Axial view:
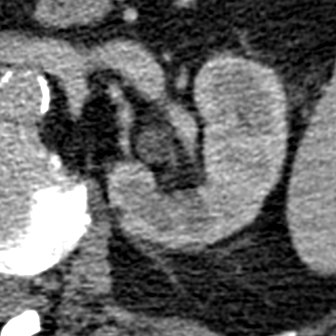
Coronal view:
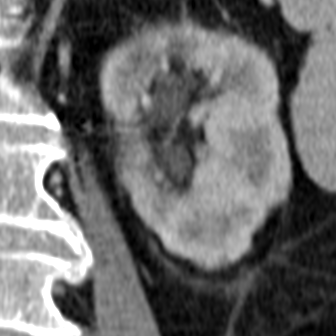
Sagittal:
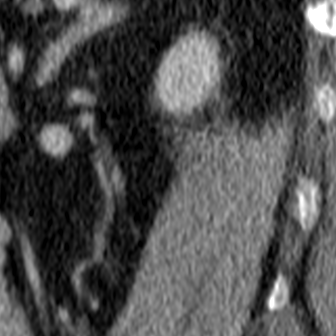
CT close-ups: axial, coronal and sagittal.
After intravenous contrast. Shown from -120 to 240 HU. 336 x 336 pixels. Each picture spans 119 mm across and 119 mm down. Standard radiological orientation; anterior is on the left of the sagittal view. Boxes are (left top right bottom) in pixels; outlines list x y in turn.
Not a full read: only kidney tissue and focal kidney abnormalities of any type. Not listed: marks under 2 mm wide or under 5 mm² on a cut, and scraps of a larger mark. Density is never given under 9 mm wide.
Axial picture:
Left kidney (105 52 291 250); the slice crosses its interpolar region.
The left kidney has a focal abnormality of 6 x 6 mm, medial part, at (100 155 118 174). 5 x 4 mm focal abnormality of the left kidney, posteromedial part, at (111 204 125 222).
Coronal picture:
Left kidney tissue: outline (178 24 204 24 213 30 242 38 257 48 272 62 278 77 279 113 282 127 288 139 290 151 292 178 290 186 284 190 286 194 283 200 272 212 266 222 251 236 251 244 238 262 231 262 227 256 222 256 221 266 212 270 203 270 178 257 142 221 139 212 120 177 122 165 120 134 115 125 114 118 108 113 101 97 100 73 102 66 121 44 133 36 148 34).
Focal abnormality of the left kidney, medial part, 10 x 5 mm, at (98 113 118 144). Focal abnormality of the left kidney, lower pole, 7 x 6 mm, at (213 253 236 274).
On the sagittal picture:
The left renal parenchyma is at (150 28 224 130).
9 x 5 mm focal abnormality of the left kidney, at (155 113 174 143).
Axial (100 155 118 174), coronal (98 113 118 144) and sagittal (155 113 174 143) show the same focal abnormality: left kidney, medial part, at the junction of the interpolar region and upper pole, 6 mm wide, 5 mm deep and 10 mm tall on these cuts.